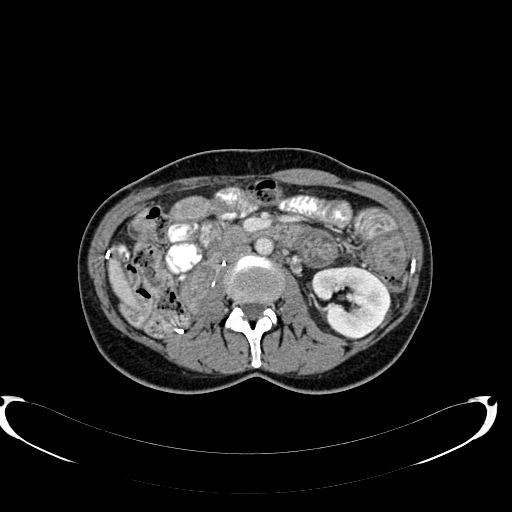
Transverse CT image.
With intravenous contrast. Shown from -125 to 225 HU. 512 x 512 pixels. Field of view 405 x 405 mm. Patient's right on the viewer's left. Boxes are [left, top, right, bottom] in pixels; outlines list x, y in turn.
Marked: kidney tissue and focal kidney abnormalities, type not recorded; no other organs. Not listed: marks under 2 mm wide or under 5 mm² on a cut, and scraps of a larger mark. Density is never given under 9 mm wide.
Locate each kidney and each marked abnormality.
The right kidney is absent. Left kidney tissue: outline [346, 267, 361, 269, 372, 274, 379, 279, 386, 287, 390, 296, 389, 309, 384, 315, 381, 324, 371, 333, 360, 338, 349, 337, 334, 330, 331, 327, 328, 320, 329, 312, 327, 307, 329, 303, 335, 303, 337, 305, 343, 306, 347, 313, 352, 310, 357, 310, 361, 307, 353, 301, 350, 302, 347, 298, 353, 298, 355, 296, 347, 295, 348, 292, 353, 292, 350, 291, 349, 288, 346, 286, 344, 290, 334, 293, 330, 300, 322, 300, 314, 292, 312, 287, 312, 280, 317, 273, 329, 269, 338, 269].
No focal abnormality is marked in the left kidney on this image.